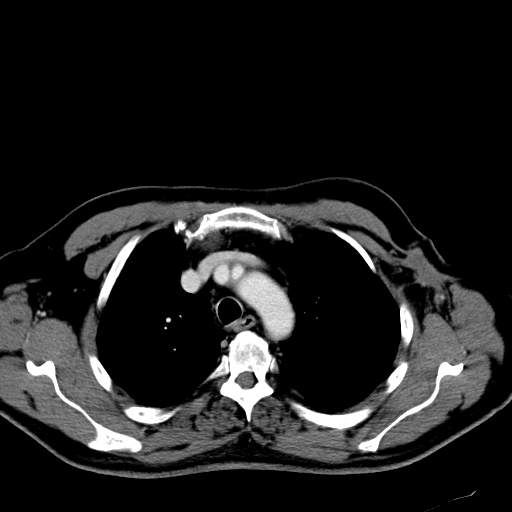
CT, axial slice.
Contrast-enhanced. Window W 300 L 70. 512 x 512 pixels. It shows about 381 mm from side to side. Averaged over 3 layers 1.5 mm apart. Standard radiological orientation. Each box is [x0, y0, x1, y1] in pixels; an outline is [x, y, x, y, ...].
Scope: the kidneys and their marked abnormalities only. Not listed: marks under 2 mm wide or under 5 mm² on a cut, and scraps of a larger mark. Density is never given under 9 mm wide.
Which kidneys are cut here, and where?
This slice is roughly 20 cm above the level of the kidneys and shows no kidney.
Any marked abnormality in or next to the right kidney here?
No.
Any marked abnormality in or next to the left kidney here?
No.